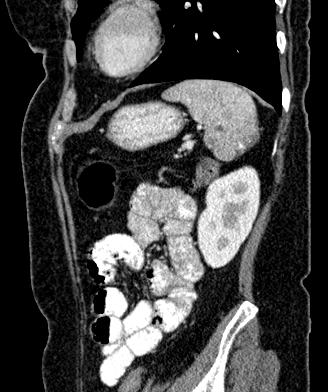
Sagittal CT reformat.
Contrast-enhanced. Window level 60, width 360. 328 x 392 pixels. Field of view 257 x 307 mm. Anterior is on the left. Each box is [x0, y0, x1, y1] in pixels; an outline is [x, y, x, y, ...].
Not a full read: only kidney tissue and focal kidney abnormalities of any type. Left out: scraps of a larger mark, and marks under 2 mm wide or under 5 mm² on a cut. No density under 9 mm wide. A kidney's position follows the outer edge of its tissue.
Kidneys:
The left renal parenchyma is at [196, 167, 261, 268].
No focal abnormality is marked in the left kidney on this image.